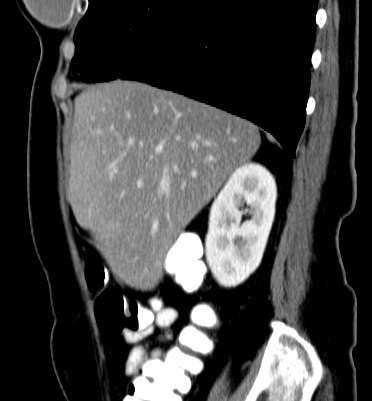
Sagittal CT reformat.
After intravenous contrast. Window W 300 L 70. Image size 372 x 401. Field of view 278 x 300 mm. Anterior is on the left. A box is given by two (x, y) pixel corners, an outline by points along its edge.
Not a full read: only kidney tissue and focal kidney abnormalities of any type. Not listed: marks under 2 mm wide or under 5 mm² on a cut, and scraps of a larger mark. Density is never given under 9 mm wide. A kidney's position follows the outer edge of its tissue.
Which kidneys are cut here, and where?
Right kidney (203, 161)-(279, 289).
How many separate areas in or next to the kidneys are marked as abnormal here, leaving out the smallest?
None.
No lesion is recorded in the right kidney on this cut.